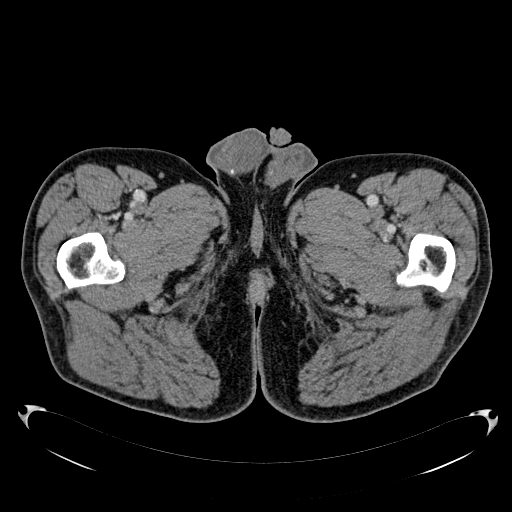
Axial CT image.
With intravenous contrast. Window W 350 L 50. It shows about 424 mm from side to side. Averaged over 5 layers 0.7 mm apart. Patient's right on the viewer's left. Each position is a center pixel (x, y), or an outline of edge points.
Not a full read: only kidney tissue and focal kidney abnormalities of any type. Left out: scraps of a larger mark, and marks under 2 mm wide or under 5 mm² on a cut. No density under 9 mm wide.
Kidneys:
This slice is about 27 cm below the level of the kidney and shows no kidney.